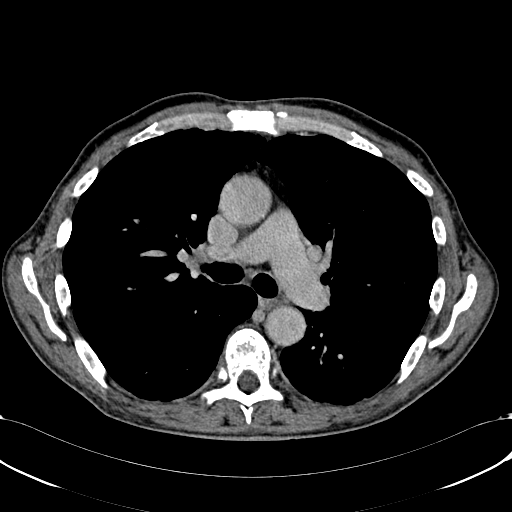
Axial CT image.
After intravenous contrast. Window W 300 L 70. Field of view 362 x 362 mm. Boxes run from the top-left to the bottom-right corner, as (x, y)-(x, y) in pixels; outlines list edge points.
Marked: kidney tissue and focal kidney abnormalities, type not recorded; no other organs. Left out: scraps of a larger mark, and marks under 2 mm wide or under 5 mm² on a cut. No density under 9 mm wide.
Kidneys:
The slice lies above the level of the kidneys, by roughly 16 cm; no kidney tissue is cut.